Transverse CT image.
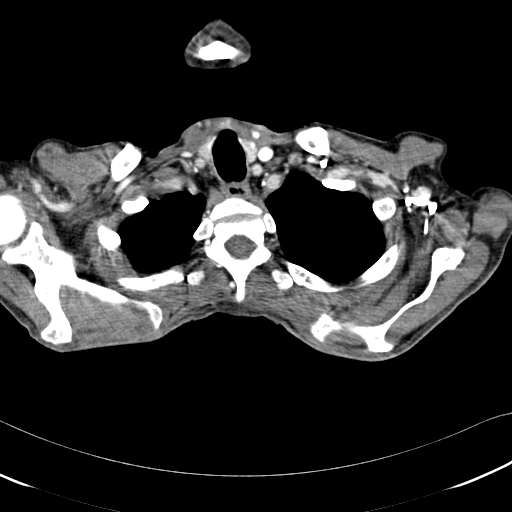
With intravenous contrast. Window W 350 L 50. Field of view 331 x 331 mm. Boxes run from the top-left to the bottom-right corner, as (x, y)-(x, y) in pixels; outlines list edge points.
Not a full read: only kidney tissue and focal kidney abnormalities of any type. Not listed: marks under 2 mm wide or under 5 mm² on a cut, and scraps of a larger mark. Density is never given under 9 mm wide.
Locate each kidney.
The slice lies above the level of the kidneys, by roughly 22 cm; no kidney tissue is cut.
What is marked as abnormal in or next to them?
None.